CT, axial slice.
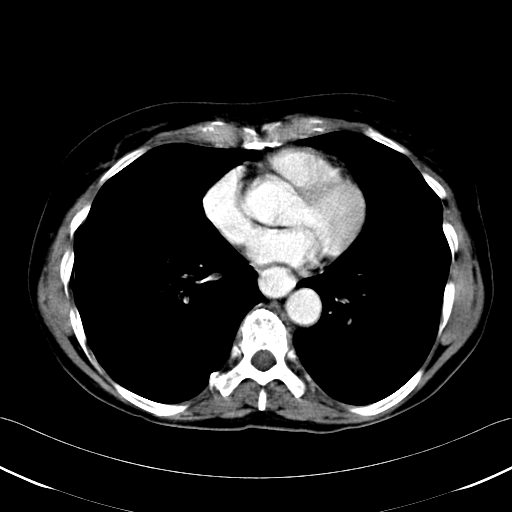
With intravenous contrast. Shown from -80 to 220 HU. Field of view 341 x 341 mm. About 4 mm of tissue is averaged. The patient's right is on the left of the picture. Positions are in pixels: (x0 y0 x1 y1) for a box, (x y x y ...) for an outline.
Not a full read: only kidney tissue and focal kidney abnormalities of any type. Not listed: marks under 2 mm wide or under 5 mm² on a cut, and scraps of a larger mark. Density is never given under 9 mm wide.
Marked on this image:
No kidney is on this slice, which lies roughly 7 cm above the level of the kidneys.